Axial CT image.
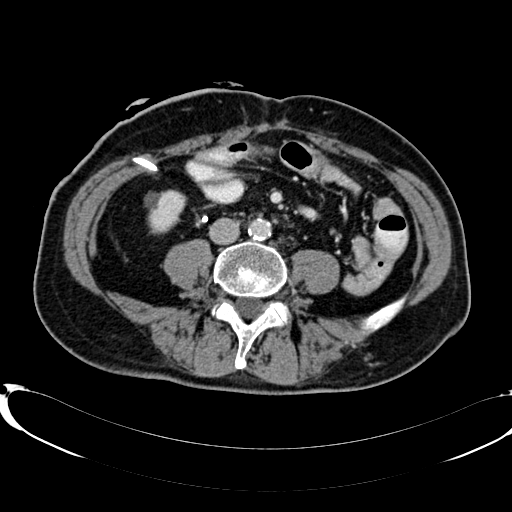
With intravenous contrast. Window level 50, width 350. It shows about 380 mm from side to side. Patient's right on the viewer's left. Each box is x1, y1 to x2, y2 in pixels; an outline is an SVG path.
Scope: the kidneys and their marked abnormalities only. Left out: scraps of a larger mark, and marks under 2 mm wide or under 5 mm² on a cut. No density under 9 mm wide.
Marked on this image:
Right kidney tissue: outline M168 190L179 191L180 193L185 195L186 197L185 209L179 215V221L177 224L173 226L170 230L164 233L152 232L150 221L148 220V217L150 216L148 210L155 209L158 206H157L160 200L161 194L165 193Z; the slice crosses its lower pole. The left kidney is not seen on this cut.
The right kidney has a focal abnormality of 16 x 14 mm, anterolateral part, at x1=142 y1=188 x2=162 y2=211; mean about 10 HU, close to water in density, lower than the kidney tissue beside it (about 130 HU).